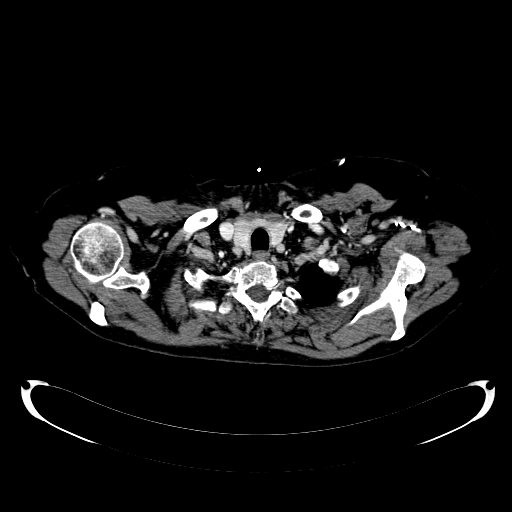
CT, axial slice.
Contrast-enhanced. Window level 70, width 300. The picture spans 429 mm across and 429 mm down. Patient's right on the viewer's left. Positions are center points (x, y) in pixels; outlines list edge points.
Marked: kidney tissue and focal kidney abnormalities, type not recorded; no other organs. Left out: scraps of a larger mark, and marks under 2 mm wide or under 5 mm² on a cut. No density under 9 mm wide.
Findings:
This slice is about 23 cm above the level of the kidney and shows no kidney.